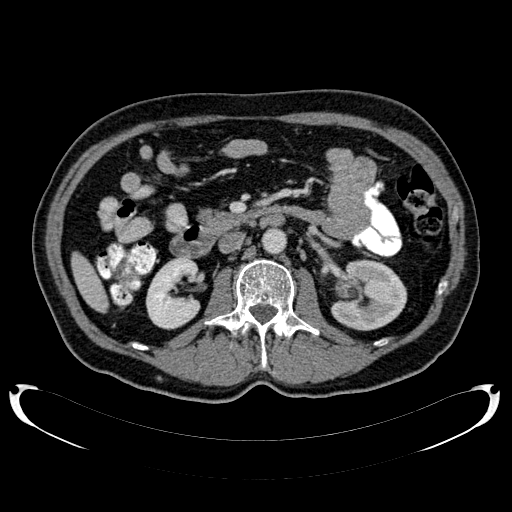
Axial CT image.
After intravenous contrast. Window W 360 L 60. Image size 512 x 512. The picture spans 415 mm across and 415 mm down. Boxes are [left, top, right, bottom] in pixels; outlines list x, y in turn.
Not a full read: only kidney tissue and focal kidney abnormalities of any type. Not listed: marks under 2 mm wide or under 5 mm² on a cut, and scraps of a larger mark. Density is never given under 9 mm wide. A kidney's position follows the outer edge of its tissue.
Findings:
The right renal parenchyma is at [145, 257, 202, 331]. Left kidney tissue: outline [355, 260, 374, 260, 375, 262, 379, 262, 389, 266, 400, 278, 408, 294, 405, 308, 394, 321, 386, 324, 385, 326, 370, 331, 361, 331, 345, 326, 344, 324, 337, 321, 333, 314, 331, 313, 333, 303, 339, 301, 355, 301, 361, 307, 367, 306, 371, 301, 369, 298, 363, 294, 365, 289, 365, 285, 363, 282, 358, 279, 348, 278, 347, 271, 345, 269, 347, 268, 347, 265, 350, 262, 354, 262], at the level of its middle third.
Lesion in the left renal pelvis, 12 by 11 mm, at [336, 281, 351, 298]; about 65 HU inside, darker than the nearby kidney tissue (about 105 HU).
The right kidney shows no marked focal abnormality here.